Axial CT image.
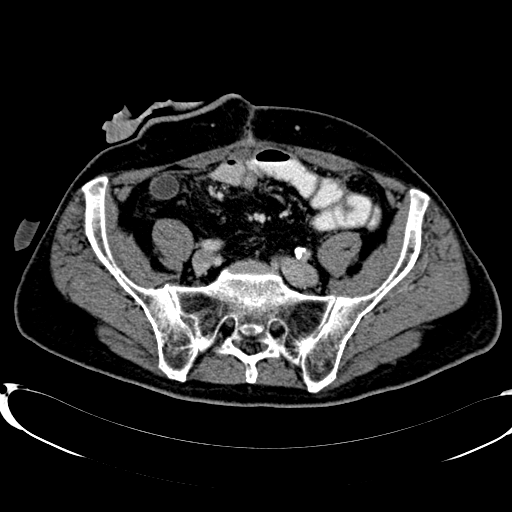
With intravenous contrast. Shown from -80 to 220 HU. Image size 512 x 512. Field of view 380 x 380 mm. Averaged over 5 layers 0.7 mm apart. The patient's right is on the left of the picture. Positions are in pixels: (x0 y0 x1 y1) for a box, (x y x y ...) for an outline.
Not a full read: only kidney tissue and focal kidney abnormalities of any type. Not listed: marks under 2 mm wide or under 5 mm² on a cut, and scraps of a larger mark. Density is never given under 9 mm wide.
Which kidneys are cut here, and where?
This slice is about 6 cm below the level of the kidney and shows no kidney.
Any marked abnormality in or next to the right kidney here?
No.
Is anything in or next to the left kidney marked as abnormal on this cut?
No.